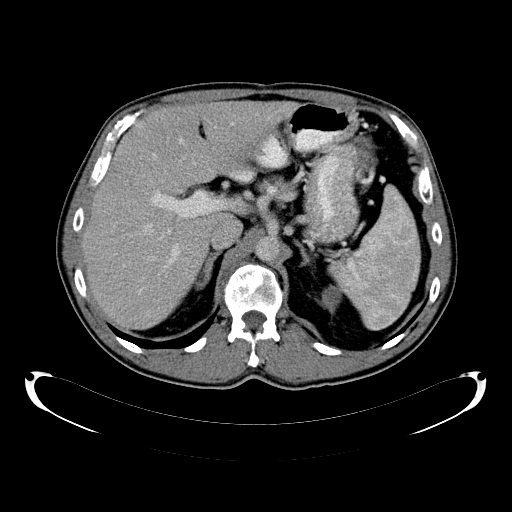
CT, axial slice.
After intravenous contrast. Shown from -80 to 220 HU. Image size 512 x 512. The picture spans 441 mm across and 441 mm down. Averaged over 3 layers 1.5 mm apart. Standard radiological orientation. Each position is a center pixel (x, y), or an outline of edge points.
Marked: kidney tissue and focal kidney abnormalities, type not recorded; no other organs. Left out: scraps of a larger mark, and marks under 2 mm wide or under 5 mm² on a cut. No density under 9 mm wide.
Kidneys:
No right kidney on this image. The left renal parenchyma is at center (328, 303).
| Finding | Site and notes | Size | Density | Location |
|---|---|---|---|---|
| lesion, left kidney | - | 16 by 13 mm | about 30 HU inside, similar to the adjacent parenchyma (30 HU) | center (331, 295) |